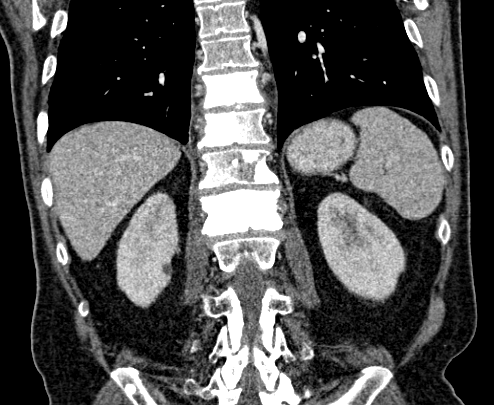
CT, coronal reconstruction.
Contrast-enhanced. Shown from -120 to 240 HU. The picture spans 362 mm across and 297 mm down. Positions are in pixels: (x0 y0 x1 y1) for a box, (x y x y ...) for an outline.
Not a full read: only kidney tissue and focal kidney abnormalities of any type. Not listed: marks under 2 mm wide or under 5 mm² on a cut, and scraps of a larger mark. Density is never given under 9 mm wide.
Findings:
Right kidney tissue: outline (156 194 167 194 173 200 176 217 178 221 179 246 174 253 170 264 166 264 162 269 162 273 164 275 169 275 168 285 156 295 153 302 149 306 142 307 135 304 133 300 119 286 117 276 117 256 121 238 133 216 141 205 152 195). Left kidney tissue: (315 191 408 302).
| Finding | Site and notes | Size | Density | Location |
|---|---|---|---|---|
| lesion, right kidney | medial part | 0.9 x 0.8 cm | - | (161 263 173 276) |
No lesion is recorded in the left kidney on this cut.